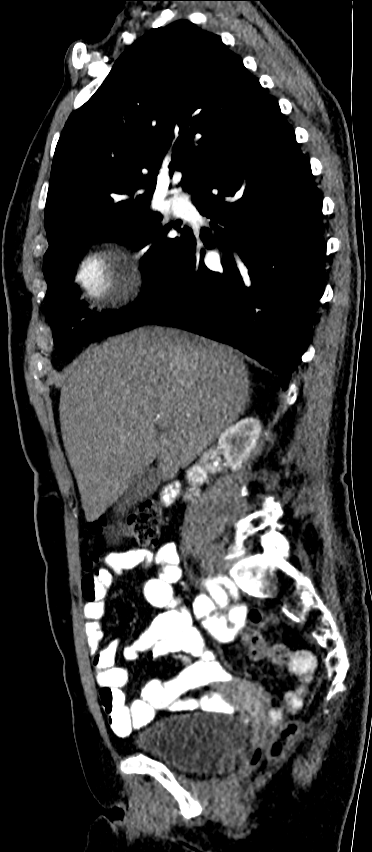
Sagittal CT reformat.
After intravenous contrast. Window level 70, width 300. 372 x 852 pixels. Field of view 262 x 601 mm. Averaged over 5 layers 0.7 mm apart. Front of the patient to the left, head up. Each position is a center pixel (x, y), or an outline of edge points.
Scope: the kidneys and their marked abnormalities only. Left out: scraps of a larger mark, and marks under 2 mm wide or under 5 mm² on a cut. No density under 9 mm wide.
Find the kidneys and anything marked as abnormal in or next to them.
Right kidney tissue: in three parts, outline (201, 461) (210, 462) (214, 465) (216, 465) (218, 467) (218, 470) (210, 472) (207, 475) (206, 479) (204, 481) (191, 484) (187, 481) (186, 476) (187, 473) (195, 465), center (193, 491) and outline (246, 418) (254, 418) (260, 421) (262, 425) (261, 433) (257, 439) (256, 447) (236, 468) (232, 469) (229, 467) (229, 462) (222, 454) (220, 448) (217, 446) (218, 439) (230, 428).
No abnormality is recorded in the right kidney on this cut.